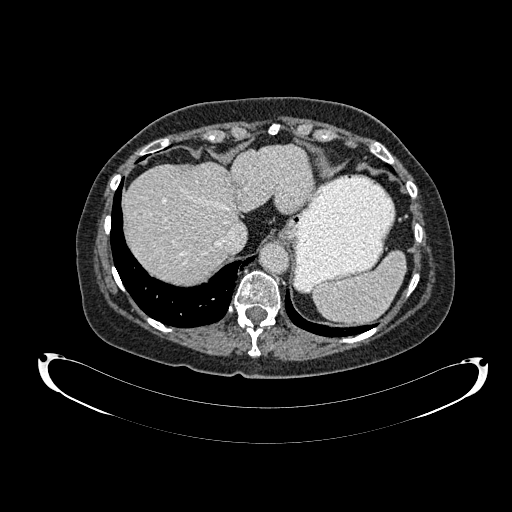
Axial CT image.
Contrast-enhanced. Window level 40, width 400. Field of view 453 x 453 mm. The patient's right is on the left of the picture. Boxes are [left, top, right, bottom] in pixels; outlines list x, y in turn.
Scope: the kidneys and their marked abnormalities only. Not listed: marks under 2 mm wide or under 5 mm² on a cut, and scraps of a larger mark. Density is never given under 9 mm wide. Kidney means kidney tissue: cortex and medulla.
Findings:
No kidney is on this slice, which lies about 4 cm above the level of the kidneys.